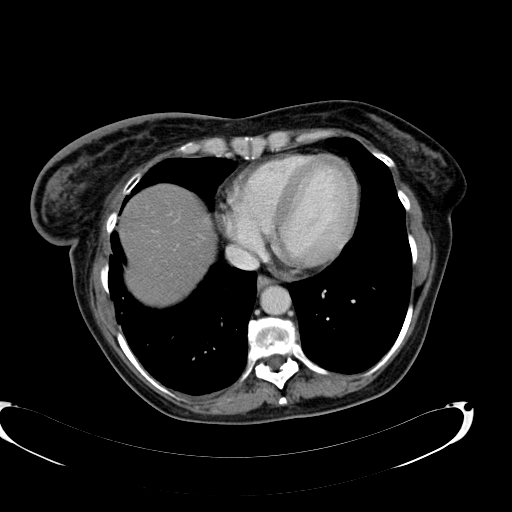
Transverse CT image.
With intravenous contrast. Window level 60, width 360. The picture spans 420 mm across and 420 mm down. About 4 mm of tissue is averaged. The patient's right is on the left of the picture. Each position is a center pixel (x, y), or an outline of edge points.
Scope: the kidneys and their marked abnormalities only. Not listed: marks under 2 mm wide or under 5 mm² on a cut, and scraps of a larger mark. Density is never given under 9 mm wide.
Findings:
The slice lies above the level of the kidneys, by about 6 cm; no kidney tissue is cut.